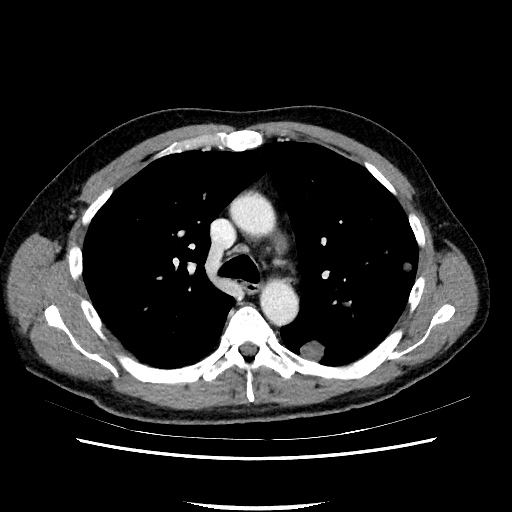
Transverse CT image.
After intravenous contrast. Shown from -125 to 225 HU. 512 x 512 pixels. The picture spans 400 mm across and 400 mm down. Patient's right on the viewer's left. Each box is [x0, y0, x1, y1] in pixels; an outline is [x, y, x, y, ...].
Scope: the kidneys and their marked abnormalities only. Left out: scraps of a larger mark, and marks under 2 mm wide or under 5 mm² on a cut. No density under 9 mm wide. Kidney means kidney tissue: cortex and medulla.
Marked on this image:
The slice lies above the level of the kidneys, by about 18 cm; no kidney tissue is cut.